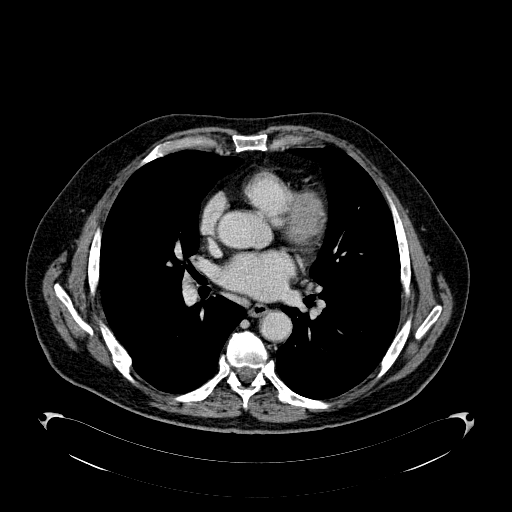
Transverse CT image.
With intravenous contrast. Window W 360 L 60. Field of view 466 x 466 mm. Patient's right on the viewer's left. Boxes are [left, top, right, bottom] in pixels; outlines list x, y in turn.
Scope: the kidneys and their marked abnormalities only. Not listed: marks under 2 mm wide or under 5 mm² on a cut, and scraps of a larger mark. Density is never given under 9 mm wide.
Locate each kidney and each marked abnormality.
The slice lies above the level of the kidneys, by roughly 16 cm; no kidney tissue is cut.